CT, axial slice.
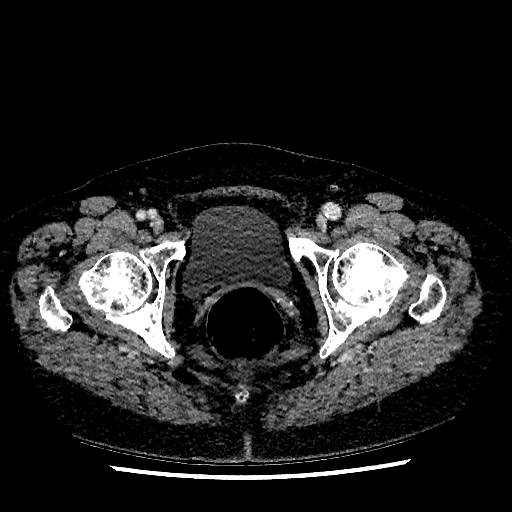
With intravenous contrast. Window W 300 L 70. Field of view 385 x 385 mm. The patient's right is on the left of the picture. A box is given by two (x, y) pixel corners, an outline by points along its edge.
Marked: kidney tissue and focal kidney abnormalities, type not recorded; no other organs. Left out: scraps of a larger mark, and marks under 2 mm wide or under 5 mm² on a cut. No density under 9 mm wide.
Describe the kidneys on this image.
No kidney is on this slice, which lies roughly 19 cm below the level of the kidneys.